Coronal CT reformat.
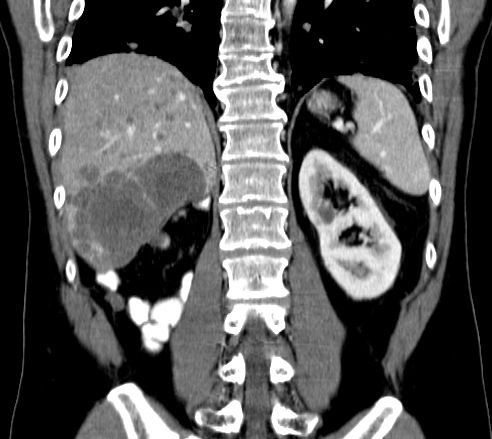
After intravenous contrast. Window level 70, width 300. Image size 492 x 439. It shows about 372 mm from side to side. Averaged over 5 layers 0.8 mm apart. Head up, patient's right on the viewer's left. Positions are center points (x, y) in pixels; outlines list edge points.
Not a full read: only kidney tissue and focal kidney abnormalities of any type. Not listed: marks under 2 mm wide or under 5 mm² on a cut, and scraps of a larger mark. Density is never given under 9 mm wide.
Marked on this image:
The right kidney is absent. Left kidney tissue: outline (313, 149) (326, 151) (340, 163) (347, 167) (356, 176) (358, 180) (369, 191) (369, 193) (377, 203) (386, 221) (396, 234) (398, 241) (401, 244) (402, 253) (397, 276) (392, 286) (385, 293) (378, 297) (364, 298) (359, 300) (353, 298) (334, 279) (324, 264) (320, 250) (319, 234) (304, 209) (299, 190) (299, 176) (303, 160) (308, 152).
The left kidney has a focal abnormality of 16 x 11 mm, medial mid portion, at center (326, 214); attenuation near 35 HU, lower than the kidney tissue beside it (about 145 HU).